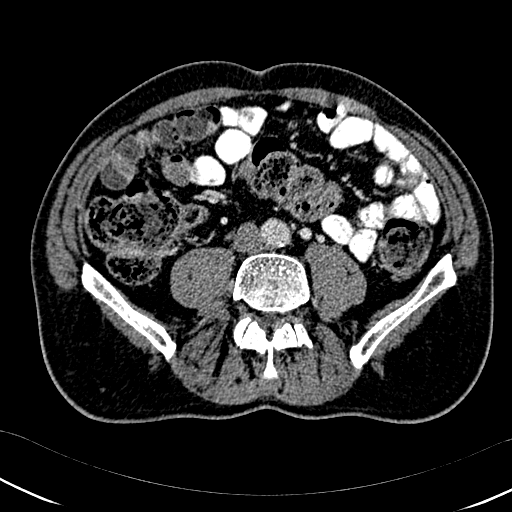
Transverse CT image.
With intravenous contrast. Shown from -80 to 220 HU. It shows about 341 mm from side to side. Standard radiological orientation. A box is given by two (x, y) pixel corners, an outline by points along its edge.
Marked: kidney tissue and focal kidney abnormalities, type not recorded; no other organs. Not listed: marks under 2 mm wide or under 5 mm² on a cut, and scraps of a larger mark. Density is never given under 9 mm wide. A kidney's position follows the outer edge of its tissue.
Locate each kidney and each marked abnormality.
This slice is about 3 cm below the level of the kidneys and shows no kidney.